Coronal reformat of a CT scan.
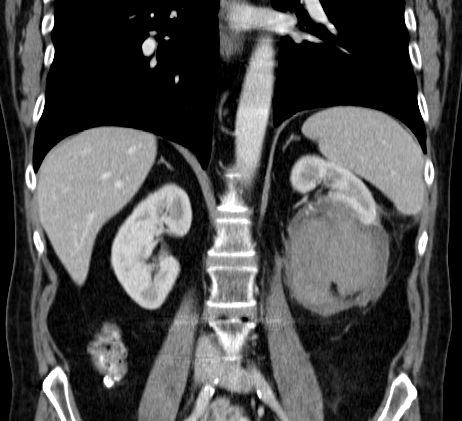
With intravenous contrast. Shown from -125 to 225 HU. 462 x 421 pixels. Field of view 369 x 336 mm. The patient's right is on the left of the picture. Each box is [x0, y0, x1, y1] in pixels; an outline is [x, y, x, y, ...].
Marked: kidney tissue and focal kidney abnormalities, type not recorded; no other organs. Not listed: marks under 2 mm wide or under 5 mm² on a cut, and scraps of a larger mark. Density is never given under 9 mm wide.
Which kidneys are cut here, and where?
The right renal parenchyma is at [109, 182, 194, 312]. Left kidney tissue: outline [308, 155, 318, 156, 328, 160, 335, 165, 344, 167, 361, 180, 371, 192, 375, 203, 379, 209, 380, 225, 379, 226, 373, 223, 362, 223, 360, 219, 361, 217, 357, 214, 356, 211, 350, 210, 344, 205, 342, 205, 339, 201, 325, 198, 324, 196, 331, 190, 327, 184, 321, 182, 307, 193, 297, 191, 291, 183, 292, 169, 299, 159].
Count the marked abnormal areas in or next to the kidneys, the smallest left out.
One.
The left kidney has a lesion of 93 mm, outline [320, 198, 334, 199, 340, 201, 343, 205, 345, 205, 351, 210, 357, 211, 357, 213, 361, 216, 360, 218, 363, 223, 377, 224, 383, 229, 383, 232, 388, 239, 387, 270, 385, 275, 385, 282, 382, 286, 382, 291, 380, 292, 379, 296, 366, 304, 356, 304, 354, 306, 345, 308, 331, 315, 321, 315, 307, 308, 295, 298, 292, 286, 288, 283, 286, 259, 288, 228, 305, 206]; about 55 HU inside, hypodense to the adjacent parenchyma (125 HU).
The right kidney shows no marked lesion here.